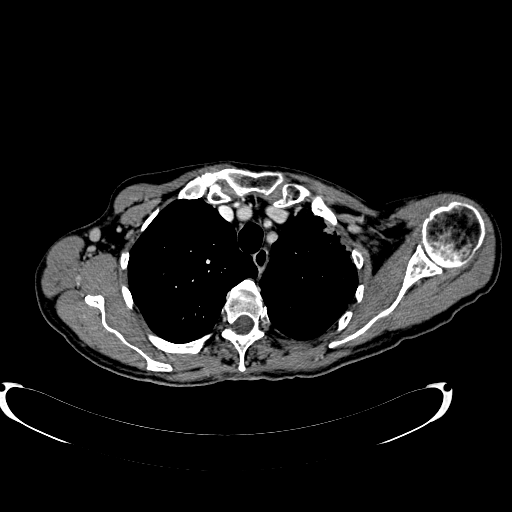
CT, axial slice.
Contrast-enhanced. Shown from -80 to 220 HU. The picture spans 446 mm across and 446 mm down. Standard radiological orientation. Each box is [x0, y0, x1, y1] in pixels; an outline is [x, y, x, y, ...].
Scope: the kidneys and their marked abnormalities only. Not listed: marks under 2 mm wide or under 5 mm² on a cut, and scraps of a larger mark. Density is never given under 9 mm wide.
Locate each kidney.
This slice is about 24 cm above the level of the kidneys and shows no kidney.
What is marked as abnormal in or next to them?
None.